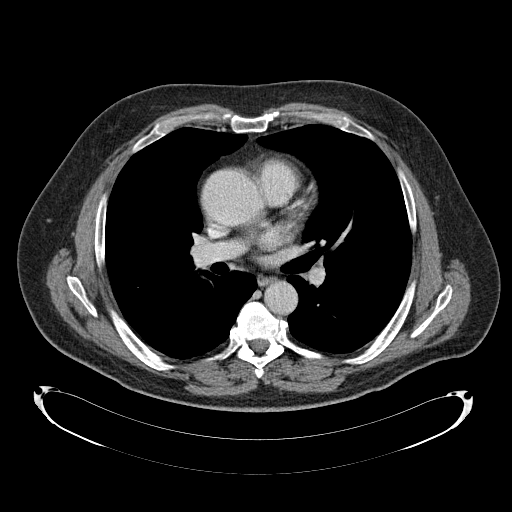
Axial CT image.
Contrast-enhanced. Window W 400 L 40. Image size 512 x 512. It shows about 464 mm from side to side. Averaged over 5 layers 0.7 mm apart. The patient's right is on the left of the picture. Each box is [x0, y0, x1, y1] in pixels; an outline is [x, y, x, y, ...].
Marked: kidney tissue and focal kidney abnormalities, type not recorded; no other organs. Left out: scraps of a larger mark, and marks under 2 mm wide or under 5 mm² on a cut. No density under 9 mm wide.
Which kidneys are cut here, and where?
No kidney is on this slice, which lies about 15 cm above the level of the kidneys.
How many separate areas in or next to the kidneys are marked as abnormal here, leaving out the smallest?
None.